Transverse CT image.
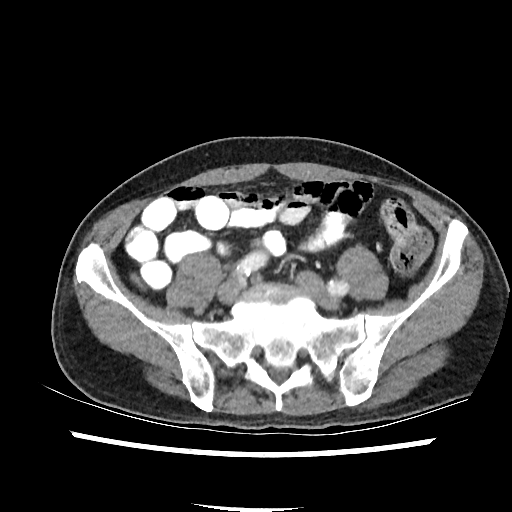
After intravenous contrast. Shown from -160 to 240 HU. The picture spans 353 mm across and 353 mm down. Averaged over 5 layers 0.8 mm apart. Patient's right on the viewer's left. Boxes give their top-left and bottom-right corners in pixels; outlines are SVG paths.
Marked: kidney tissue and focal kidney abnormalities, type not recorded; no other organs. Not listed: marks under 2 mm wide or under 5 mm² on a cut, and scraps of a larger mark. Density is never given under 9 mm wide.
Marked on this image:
No kidney is on this slice, which lies about 8 cm below the level of the kidneys.